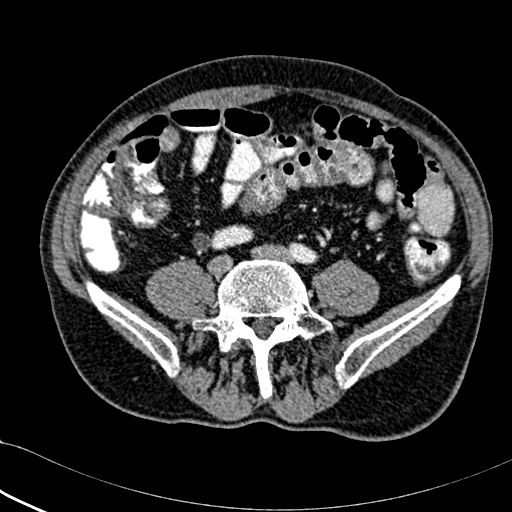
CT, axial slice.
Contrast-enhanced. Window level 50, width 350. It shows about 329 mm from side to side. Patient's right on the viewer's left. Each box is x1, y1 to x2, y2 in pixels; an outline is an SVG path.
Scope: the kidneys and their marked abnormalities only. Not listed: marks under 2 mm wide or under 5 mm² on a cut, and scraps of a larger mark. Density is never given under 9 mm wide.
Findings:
The slice lies below the level of the kidney, by about 4 cm; no kidney tissue is cut.